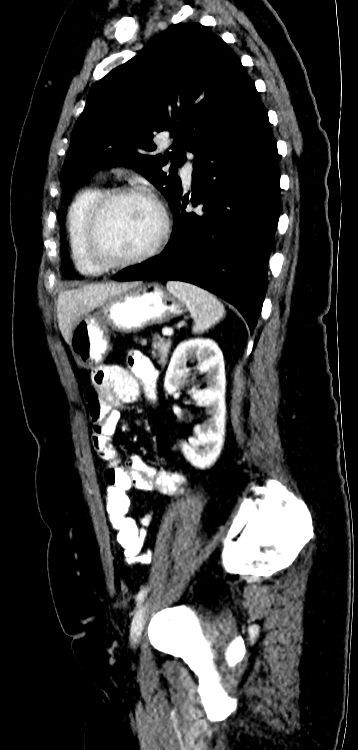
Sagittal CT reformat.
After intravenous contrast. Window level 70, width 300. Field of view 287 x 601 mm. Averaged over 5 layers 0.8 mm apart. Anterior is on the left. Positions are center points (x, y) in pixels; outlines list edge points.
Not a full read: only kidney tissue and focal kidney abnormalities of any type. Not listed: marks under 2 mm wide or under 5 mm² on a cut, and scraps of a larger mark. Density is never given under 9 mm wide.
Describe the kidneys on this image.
Left kidney tissue: outline (192, 338) (208, 338) (215, 341) (224, 359) (226, 385) (225, 431) (223, 449) (214, 462) (207, 468) (197, 468) (193, 466) (187, 460) (181, 449) (181, 444) (183, 443) (188, 444) (195, 449) (200, 447) (200, 442) (194, 432) (194, 428) (204, 421) (206, 409) (198, 404) (191, 397) (191, 393) (196, 391) (197, 389) (202, 389) (209, 382) (206, 376) (204, 374) (194, 371) (191, 380) (191, 385) (187, 388) (179, 387) (173, 393) (167, 392) (164, 386) (166, 371) (168, 369) (171, 358) (177, 346) (181, 342).
No focal abnormality is marked in the left kidney on this image.